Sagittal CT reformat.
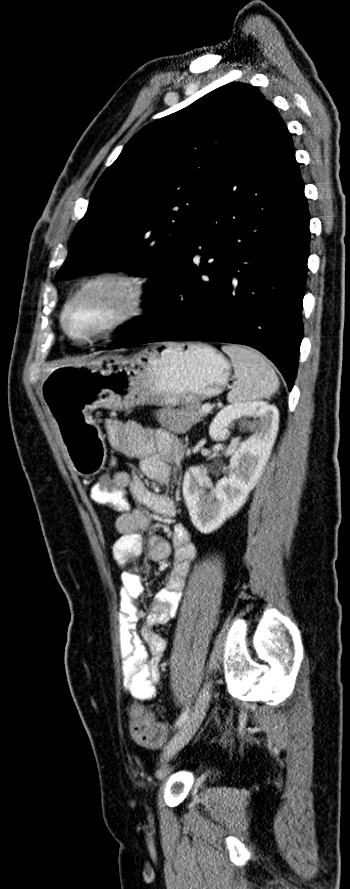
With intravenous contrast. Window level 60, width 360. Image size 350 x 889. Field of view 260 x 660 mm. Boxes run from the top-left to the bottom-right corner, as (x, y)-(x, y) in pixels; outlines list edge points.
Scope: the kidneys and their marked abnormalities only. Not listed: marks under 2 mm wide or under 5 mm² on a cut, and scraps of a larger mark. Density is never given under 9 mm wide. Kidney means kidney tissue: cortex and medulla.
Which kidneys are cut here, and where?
Left kidney tissue: outline (251, 401) (265, 402) (272, 405) (278, 410) (279, 424) (274, 445) (268, 461) (261, 472) (258, 482) (249, 491) (242, 506) (233, 515) (228, 517) (215, 530) (210, 533) (204, 533) (191, 520) (189, 509) (183, 495) (184, 475) (193, 467) (205, 470) (207, 476) (215, 487) (219, 481) (227, 478) (230, 475) (232, 470) (231, 461) (236, 452) (236, 450) (231, 445) (231, 442) (234, 438) (239, 438) (243, 441) (245, 440) (255, 432) (251, 429) (235, 428) (231, 430) (230, 435) (226, 440) (215, 440) (210, 434) (210, 426) (218, 414) (225, 407) (236, 403).
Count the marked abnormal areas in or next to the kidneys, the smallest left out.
None.
The left kidney shows no marked focal abnormality here.